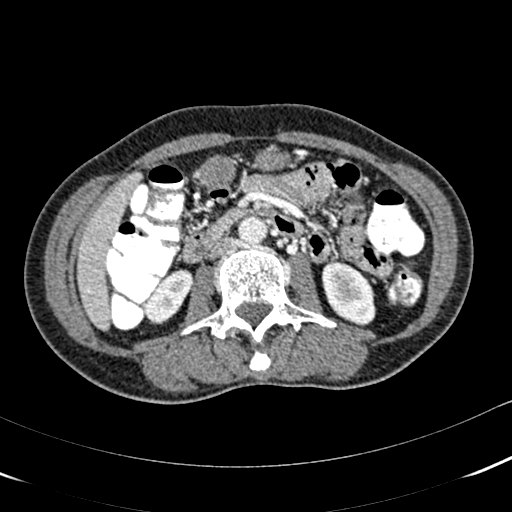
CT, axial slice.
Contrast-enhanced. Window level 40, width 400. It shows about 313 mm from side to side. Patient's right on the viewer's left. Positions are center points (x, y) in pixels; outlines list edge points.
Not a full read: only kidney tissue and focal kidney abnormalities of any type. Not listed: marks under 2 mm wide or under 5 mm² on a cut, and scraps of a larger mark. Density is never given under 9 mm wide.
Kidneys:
Right kidney tissue: outline (179, 271) (185, 271) (190, 274) (192, 283) (190, 290) (183, 300) (179, 309) (166, 321) (157, 323) (155, 321) (150, 320) (143, 312) (147, 305) (148, 300) (172, 274); the slice crosses its lower pole. Left kidney tissue: outline (332, 262) (344, 263) (345, 265) (352, 267) (354, 270) (357, 270) (364, 278) (366, 278) (366, 280) (370, 283) (371, 287) (373, 288) (373, 292) (375, 293) (375, 317) (373, 318) (373, 321) (369, 322) (365, 326) (360, 326) (359, 324) (355, 324) (354, 322) (348, 321) (344, 317) (337, 314) (334, 311) (334, 309) (330, 306) (329, 300) (327, 299) (326, 291) (324, 290) (322, 272) (324, 271) (324, 267) (327, 263), cut through its lower pole.
No lesion is recorded in either kidney on this cut.